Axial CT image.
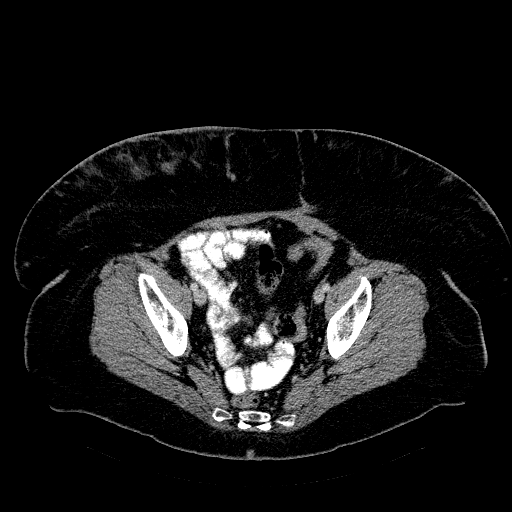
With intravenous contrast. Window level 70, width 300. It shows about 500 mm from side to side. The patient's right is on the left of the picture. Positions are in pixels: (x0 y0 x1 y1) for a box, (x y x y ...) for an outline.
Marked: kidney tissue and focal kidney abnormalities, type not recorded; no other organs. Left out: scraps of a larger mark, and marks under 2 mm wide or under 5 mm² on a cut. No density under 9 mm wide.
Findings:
This slice is about 16 cm below the level of the kidneys and shows no kidney.